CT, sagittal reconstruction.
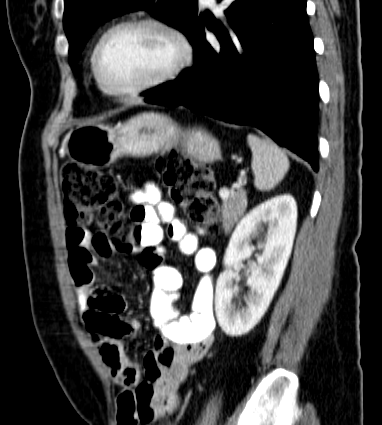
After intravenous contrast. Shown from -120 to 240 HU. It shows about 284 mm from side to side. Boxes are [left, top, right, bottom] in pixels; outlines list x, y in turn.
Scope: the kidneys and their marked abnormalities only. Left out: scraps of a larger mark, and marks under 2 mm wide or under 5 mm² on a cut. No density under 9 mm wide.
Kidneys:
Left kidney tissue: [212, 192, 300, 339].
No focal abnormality is marked in the left kidney on this image.